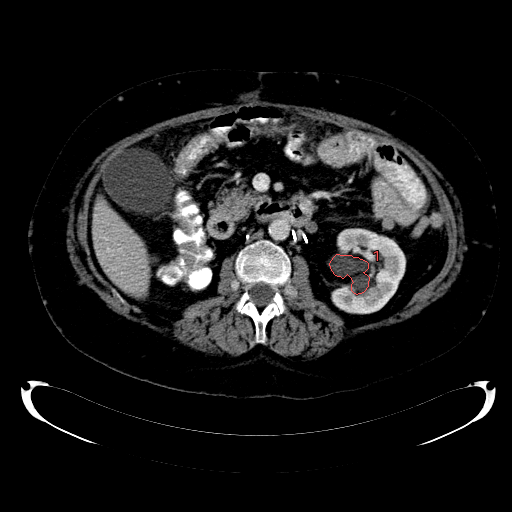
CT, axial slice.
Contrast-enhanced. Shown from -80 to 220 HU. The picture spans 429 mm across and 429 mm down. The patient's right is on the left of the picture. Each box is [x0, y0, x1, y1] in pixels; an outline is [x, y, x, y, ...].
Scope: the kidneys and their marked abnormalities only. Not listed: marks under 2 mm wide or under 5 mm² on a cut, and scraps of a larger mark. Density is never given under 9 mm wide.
The right renal fossa holds no kidney. Left kidney tissue: outline [346, 229, 365, 229, 379, 235, 387, 236, 388, 238, 394, 240, 405, 254, 406, 271, 403, 275, 399, 286, 397, 287, 394, 296, 383, 308, 375, 311, 374, 313, 347, 313, 346, 311, 341, 310, 335, 306, 332, 301, 332, 292, 335, 289, 342, 288, 343, 286, 350, 286, 350, 288, 357, 295, 364, 294, 366, 291, 373, 288, 376, 285, 377, 273, 384, 266, 384, 261, 382, 256, 376, 251, 372, 251, 371, 249, 366, 249, 364, 247, 356, 247, 350, 250, 349, 252, 341, 253, 338, 247, 338, 236, 341, 232, 343, 232], at the level of its mid portion.
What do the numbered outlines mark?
1. Area marked in the left renal sinus, lesion or part of the collecting system, not told apart; mean about 10 HU, lower than the kidney tissue beside it (about 95 HU).